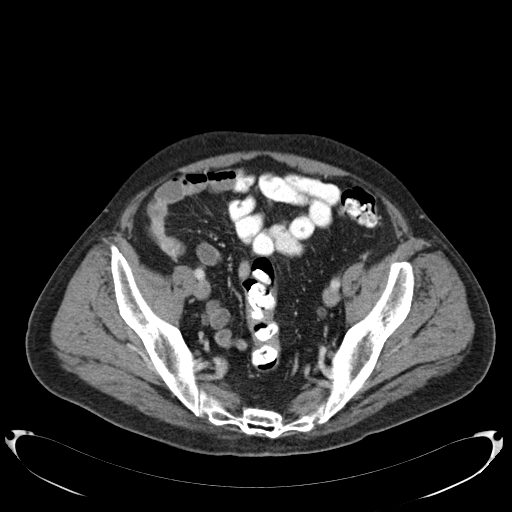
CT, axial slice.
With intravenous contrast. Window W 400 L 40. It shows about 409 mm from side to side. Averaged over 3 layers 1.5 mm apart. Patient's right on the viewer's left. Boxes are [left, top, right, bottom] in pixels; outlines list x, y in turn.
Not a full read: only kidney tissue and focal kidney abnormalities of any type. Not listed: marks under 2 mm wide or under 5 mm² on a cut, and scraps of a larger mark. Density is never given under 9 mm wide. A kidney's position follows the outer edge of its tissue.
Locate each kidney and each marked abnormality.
The slice lies below the level of the kidneys, by roughly 12 cm; no kidney tissue is cut.